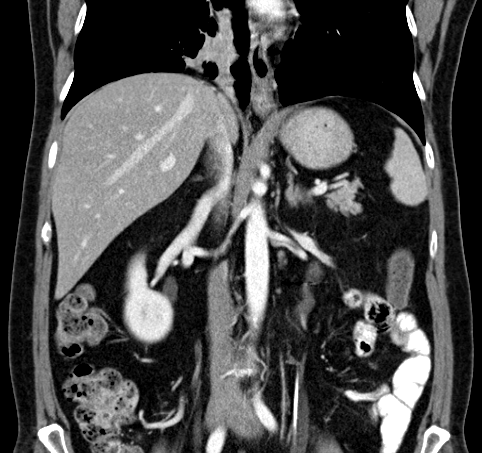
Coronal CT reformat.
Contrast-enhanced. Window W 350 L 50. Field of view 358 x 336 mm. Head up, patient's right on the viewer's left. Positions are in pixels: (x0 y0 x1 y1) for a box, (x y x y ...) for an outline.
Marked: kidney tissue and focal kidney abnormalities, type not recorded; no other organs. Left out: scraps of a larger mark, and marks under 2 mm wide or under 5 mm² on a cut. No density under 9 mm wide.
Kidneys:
The right renal parenchyma is at (123 255 175 345). No left kidney on this image.
No focal lesion is recorded in the right kidney on this cut.